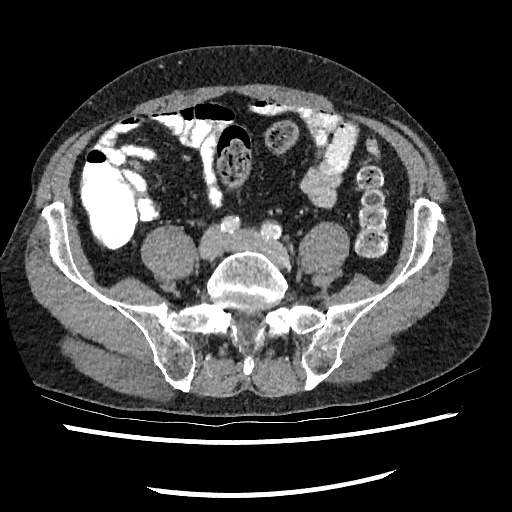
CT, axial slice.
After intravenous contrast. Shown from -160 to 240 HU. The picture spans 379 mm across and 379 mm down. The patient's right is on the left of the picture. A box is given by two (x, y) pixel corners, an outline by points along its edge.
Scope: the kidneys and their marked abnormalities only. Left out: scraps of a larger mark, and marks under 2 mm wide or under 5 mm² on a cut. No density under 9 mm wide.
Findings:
No kidney is on this slice, which lies about 8 cm below the level of the kidneys.